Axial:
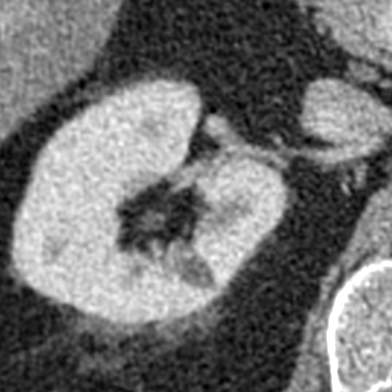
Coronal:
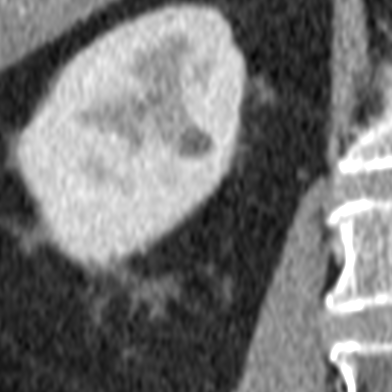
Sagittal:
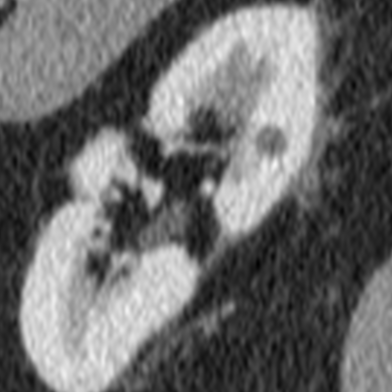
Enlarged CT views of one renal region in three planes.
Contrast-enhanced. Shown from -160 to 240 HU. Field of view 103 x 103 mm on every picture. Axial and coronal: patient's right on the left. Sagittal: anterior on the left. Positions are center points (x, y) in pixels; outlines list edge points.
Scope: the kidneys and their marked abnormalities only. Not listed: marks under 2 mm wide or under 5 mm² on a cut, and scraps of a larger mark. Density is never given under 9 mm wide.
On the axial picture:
Right kidney tissue: outline (156, 81) (185, 81) (194, 85) (200, 91) (200, 97) (203, 100) (203, 115) (197, 127) (197, 133) (179, 169) (167, 175) (161, 183) (129, 198) (118, 209) (118, 219) (121, 222) (121, 241) (119, 243) (121, 248) (125, 251) (147, 251) (155, 256) (160, 253) (172, 239) (187, 241) (194, 234) (209, 206) (206, 200) (206, 181) (222, 157) (242, 160) (246, 163) (257, 163) (281, 175) (287, 187) (287, 212) (284, 218) (235, 270) (229, 279) (229, 285) (208, 303) (187, 315) (167, 315) (157, 321) (149, 321) (145, 324) (121, 324) (108, 318) (90, 315) (87, 312) (78, 312) (34, 288) (16, 267) (16, 259) (13, 255) (13, 220) (19, 213) (22, 196) (30, 182) (31, 172) (40, 152) (45, 144) (72, 117) (116, 93) (122, 93) (125, 90).
| Finding and side | Description | Size on this cut | Attenuation | Position |
|---|---|---|---|---|
| focal lesion, right kidney | posteromedial part | 14 x 9 mm | - | center (194, 270) |
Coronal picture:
Right kidney tissue: outline (171, 3) (208, 3) (219, 9) (245, 55) (244, 97) (239, 103) (236, 119) (232, 170) (215, 188) (205, 203) (186, 218) (146, 241) (125, 257) (108, 264) (82, 264) (63, 250) (62, 245) (52, 234) (28, 194) (21, 163) (22, 130) (41, 103) (43, 95) (52, 86) (74, 54) (117, 26) (125, 24) (150, 9) (163, 8).
| Finding and side | Description | Size on this cut | Attenuation | Position |
|---|---|---|---|---|
| focal lesion, right kidney | medial part | 11 x 9 mm | - | center (194, 140) |
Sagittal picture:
Right kidney tissue: in two parts, outline (103, 128) (110, 128) (133, 142) (139, 172) (130, 182) (117, 182) (102, 198) (99, 215) (92, 231) (100, 239) (87, 250) (93, 277) (104, 280) (120, 276) (144, 254) (154, 253) (164, 247) (183, 247) (192, 256) (200, 272) (200, 280) (190, 301) (148, 337) (122, 370) (104, 388) (97, 391) (57, 391) (37, 375) (24, 350) (20, 332) (20, 295) (29, 272) (29, 266) (34, 258) (37, 243) (53, 214) (72, 198) (72, 169) (87, 142) and outline (254, 3) (294, 3) (302, 8) (312, 8) (318, 11) (319, 112) (302, 164) (285, 196) (250, 234) (240, 240) (224, 242) (220, 240) (213, 204) (219, 180) (224, 171) (227, 147) (238, 131) (231, 124) (222, 121) (213, 112) (206, 113) (189, 128) (151, 127) (148, 119) (149, 100) (155, 84) (168, 69) (174, 57) (207, 26) (235, 9) (247, 8).
| Finding and side | Description | Size on this cut | Attenuation | Position |
|---|---|---|---|---|
| focal lesion, right kidney | posterior part | 9 x 9 mm | - | center (270, 141) |
Axial center (194, 270), coronal center (194, 140) and sagittal center (270, 141) show the same focal lesion: right kidney, posteromedial part, at the junction of the middle third and upper third, 12 mm wide, 10 mm deep and 9 mm tall on these cuts.